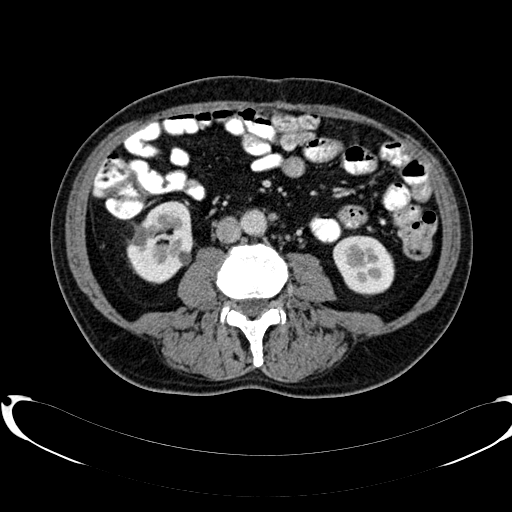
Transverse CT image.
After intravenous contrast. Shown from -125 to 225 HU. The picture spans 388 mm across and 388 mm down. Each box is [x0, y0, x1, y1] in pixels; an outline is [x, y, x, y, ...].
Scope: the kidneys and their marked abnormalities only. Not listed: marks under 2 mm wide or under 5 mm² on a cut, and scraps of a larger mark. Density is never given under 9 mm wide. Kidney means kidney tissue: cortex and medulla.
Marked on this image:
Right kidney tissue: outline [170, 201, 176, 201, 185, 205, 190, 212, 191, 239, 193, 240, 193, 248, 191, 249, 190, 253, 183, 251, 180, 254, 179, 260, 183, 264, 174, 276, 171, 277, 168, 281, 162, 282, 161, 284, 154, 284, 153, 282, 146, 281, 144, 278, 139, 276, 133, 269, 131, 261, 128, 257, 128, 245, 129, 241, 132, 240, 135, 244, 138, 245, 145, 245, 147, 243, 148, 230, 144, 227, 140, 227, 140, 224, 144, 221, 146, 216, 153, 208, 159, 206, 162, 203]. Left kidney [331, 234, 397, 296]; the slice crosses its lower pole.
The right kidney has a focal lesion of 15 x 13 mm, lateral part, at [132, 226, 149, 246]; about 30 HU inside, lower than the kidney tissue beside it (about 135 HU). Focal lesion of the right kidney, posteromedial part, 11 x 10 mm, at [178, 250, 193, 266]; attenuation near 15 HU, near water density, lower than the kidney tissue beside it (about 140 HU).
No focal lesion is recorded in the left kidney on this cut.
Impression: two marked focal lesions on this image; the largest, on the right, measures 15 x 13 mm.